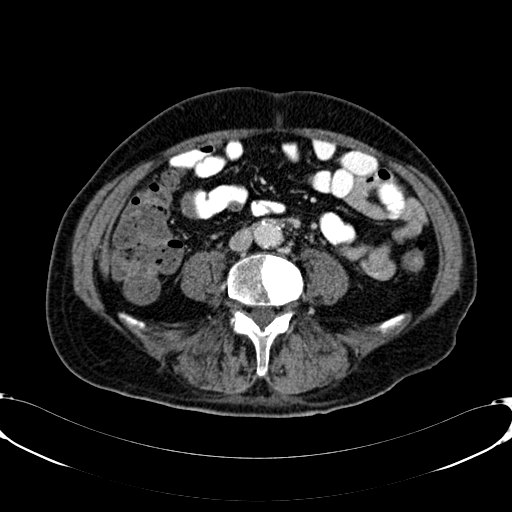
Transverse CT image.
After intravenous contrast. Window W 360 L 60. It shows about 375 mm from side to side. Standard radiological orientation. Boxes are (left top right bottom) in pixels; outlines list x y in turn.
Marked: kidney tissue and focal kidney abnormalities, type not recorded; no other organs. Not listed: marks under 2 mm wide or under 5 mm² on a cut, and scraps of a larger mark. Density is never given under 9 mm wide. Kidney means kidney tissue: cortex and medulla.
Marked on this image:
The slice lies below the level of the kidneys, by less than 3 cm; no kidney tissue is cut.